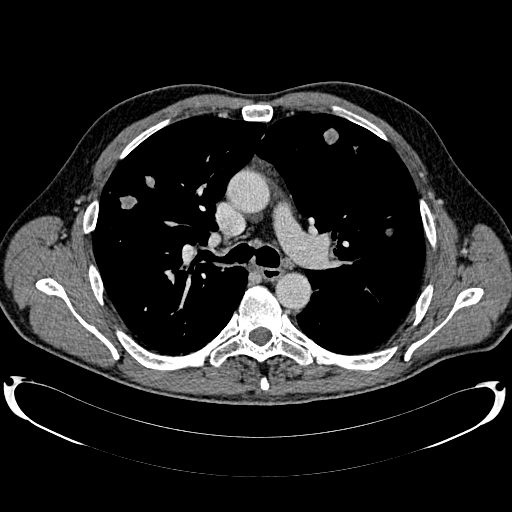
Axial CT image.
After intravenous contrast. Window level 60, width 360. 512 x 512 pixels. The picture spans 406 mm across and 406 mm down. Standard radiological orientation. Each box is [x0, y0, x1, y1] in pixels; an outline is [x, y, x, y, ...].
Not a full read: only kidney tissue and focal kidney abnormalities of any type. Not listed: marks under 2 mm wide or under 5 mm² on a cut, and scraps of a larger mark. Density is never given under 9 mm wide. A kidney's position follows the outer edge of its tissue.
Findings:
This slice is roughly 18 cm above the level of the kidneys and shows no kidney.